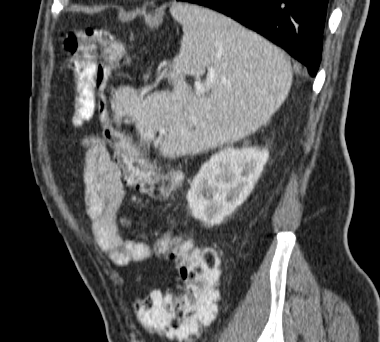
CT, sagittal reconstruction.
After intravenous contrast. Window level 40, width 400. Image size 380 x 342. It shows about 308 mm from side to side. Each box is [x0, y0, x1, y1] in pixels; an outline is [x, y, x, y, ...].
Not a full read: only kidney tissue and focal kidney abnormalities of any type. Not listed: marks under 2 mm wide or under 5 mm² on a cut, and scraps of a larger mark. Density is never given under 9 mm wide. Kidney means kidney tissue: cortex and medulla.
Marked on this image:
Left kidney tissue: outline [228, 148, 267, 148, 269, 152, 269, 159, 265, 164, 264, 170, 260, 175, 259, 180, 254, 186, 253, 191, 247, 199, 236, 211, 233, 212, 233, 214, 225, 222, 223, 222, 219, 226, 207, 228, 191, 214, 186, 195, 190, 188, 191, 182, 202, 165, 217, 152, 221, 152].
Focal abnormality of the left kidney, at [226, 197, 232, 203]; under 5 mm on this cut. 5 x 4 mm focal abnormality of the left kidney, posterior part, at [240, 169, 248, 177].
Summary: two marked focal abnormalities.